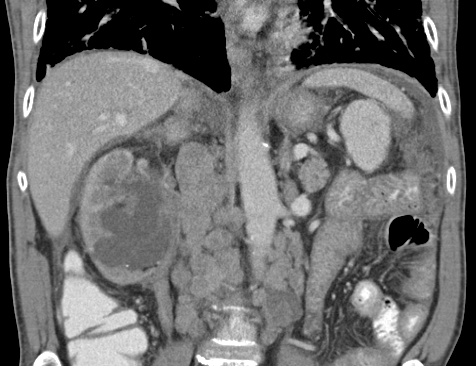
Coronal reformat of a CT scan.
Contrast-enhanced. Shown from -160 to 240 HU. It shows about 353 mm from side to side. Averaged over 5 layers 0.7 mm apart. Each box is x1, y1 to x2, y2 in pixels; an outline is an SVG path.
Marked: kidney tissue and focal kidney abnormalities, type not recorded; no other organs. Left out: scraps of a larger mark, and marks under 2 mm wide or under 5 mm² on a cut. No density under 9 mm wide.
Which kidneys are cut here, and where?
Right kidney tissue: in two parts, outline M116 148H128L132 152V169L119 196H115L112 193L99 192L95 193L91 200L93 203L107 207L101 217L104 234L93 248L99 259L110 266L129 265L134 269H155L154 272H151L148 275L147 281L133 284H115L106 279L102 275L96 263L92 260L86 251L85 243L82 237V230L78 218L80 209V194L88 171L102 155Z and x1=161 y1=192 x2=187 y2=209. The left kidney is not seen on this cut.
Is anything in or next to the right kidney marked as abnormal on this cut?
Yes. Abnormality of the right kidney, 35 x 11 mm, outline M96 192L113 193L121 200L130 203L133 206L136 207L137 210L135 212H129L122 205H118L114 207H105L93 204L91 203V199L93 194Z; attenuation near 50 HU.
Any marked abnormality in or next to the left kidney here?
No.